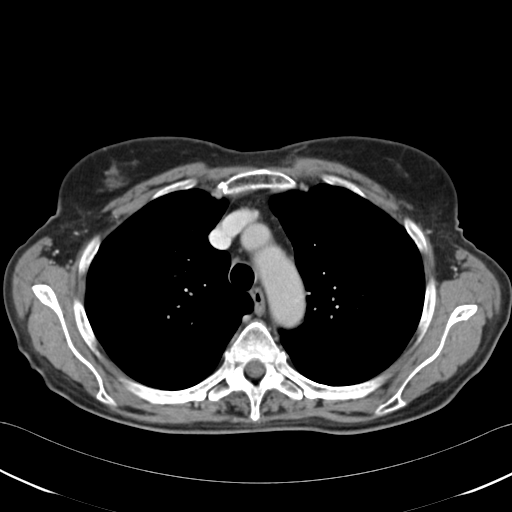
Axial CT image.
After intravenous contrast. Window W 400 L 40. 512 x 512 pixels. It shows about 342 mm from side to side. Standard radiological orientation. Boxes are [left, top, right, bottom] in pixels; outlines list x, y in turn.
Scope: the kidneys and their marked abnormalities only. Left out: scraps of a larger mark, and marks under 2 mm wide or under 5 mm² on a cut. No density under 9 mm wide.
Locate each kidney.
The slice lies above the level of the kidneys, by about 20 cm; no kidney tissue is cut.
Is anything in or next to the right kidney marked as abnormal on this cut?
No.
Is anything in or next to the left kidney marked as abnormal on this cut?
No.